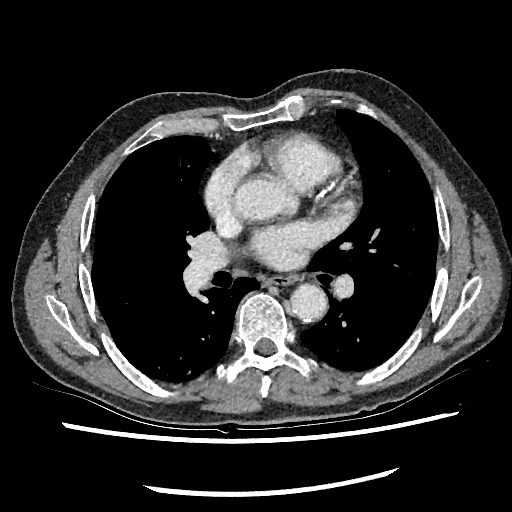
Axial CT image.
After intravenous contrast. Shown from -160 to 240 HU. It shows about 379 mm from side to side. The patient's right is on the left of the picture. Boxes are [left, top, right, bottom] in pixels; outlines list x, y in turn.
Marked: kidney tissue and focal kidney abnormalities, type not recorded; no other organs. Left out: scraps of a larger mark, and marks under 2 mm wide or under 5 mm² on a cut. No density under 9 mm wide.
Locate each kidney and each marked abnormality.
This slice is roughly 14 cm above the level of the kidneys and shows no kidney.